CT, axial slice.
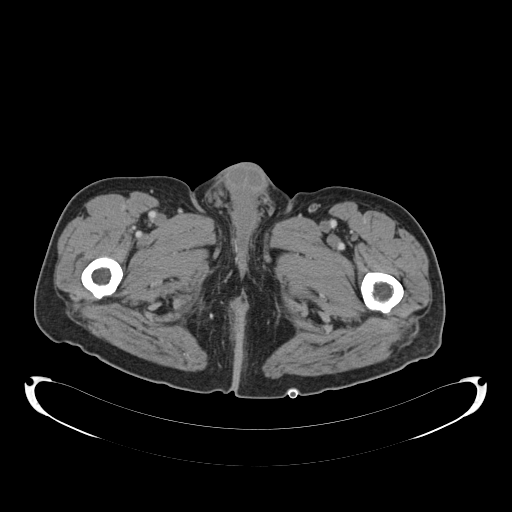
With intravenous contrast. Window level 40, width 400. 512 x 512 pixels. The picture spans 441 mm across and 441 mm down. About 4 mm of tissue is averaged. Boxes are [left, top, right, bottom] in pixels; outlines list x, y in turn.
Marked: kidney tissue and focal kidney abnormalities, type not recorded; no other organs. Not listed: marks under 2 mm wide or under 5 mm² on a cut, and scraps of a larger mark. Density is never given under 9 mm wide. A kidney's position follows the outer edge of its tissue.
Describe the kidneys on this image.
This slice is about 19 cm below the level of the kidneys and shows no kidney.